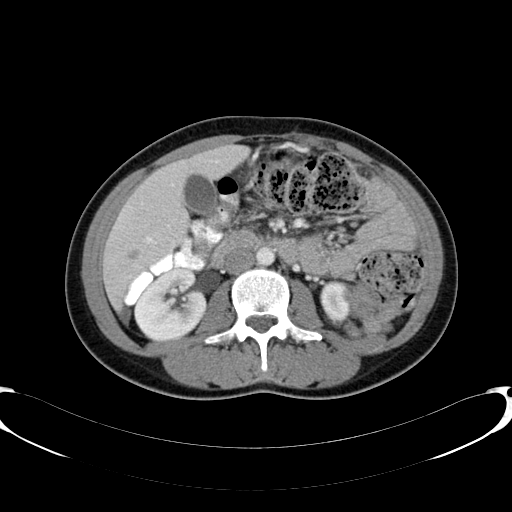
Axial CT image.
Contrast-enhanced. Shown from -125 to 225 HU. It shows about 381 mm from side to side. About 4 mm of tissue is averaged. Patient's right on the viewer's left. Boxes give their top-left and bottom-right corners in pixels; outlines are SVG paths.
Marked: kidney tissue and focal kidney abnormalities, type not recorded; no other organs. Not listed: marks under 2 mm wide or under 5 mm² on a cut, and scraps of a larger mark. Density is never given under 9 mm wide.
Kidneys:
Right kidney x1=132 y1=268 x2=208 y2=342. Left kidney tissue: x1=319 y1=279 x2=350 y2=328.
Lesion of the left kidney, 46 x 44 mm, outline M353 282L364 283L370 290L382 295L390 296L398 301V308L387 322L386 323L388 324V327L384 333L377 334V336L375 335L372 337L346 336L349 334L346 331V326L352 325L356 328L359 326L361 323L360 319L352 312H350V305L343 300L344 292Z; average density 55 HU, darker than the nearby kidney tissue (about 145 HU).
No focal abnormality is marked in the right kidney on this image.